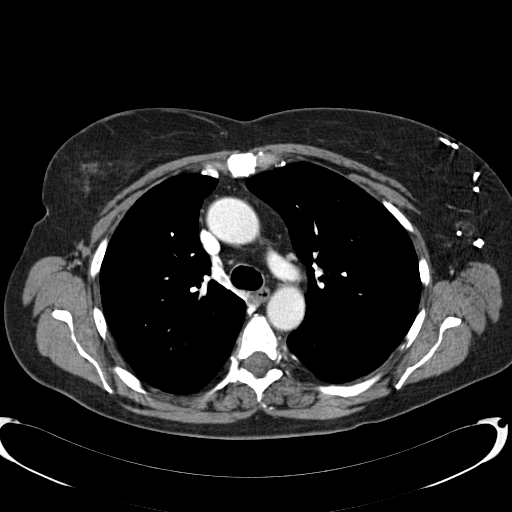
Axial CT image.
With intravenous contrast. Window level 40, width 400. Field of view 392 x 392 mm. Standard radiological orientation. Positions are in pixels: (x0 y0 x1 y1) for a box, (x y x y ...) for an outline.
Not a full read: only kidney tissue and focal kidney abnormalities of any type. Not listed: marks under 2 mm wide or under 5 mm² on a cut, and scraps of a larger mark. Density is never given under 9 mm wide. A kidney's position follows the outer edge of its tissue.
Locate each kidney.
No kidney is on this slice, which lies about 20 cm above the level of the kidneys.
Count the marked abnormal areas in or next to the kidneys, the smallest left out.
None.